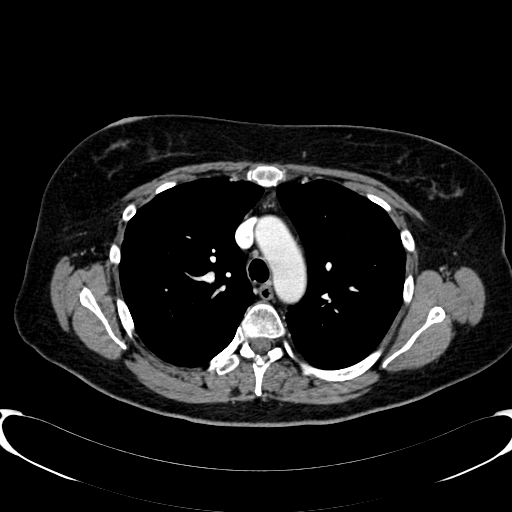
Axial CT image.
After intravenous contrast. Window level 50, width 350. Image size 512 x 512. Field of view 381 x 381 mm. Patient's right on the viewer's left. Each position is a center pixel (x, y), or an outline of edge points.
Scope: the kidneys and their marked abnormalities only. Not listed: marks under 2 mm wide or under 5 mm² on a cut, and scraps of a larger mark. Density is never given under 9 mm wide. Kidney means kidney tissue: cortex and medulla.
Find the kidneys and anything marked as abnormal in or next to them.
This slice is roughly 20 cm above the level of the kidneys and shows no kidney.